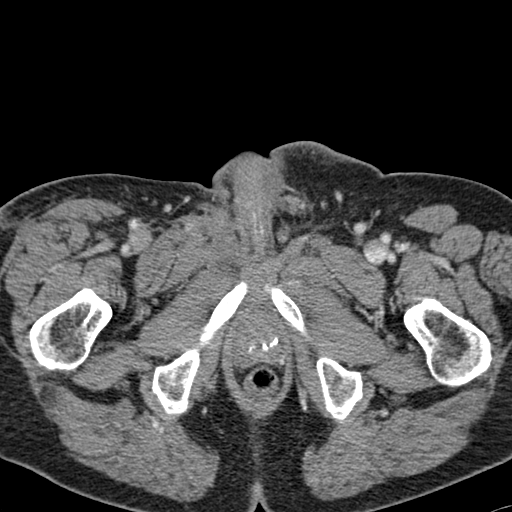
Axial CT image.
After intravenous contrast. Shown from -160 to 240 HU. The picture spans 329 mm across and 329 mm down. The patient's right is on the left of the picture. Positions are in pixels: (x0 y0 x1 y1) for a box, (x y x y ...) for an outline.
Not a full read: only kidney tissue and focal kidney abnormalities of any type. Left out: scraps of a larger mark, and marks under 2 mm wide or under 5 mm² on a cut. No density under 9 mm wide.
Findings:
The slice lies below the level of the kidneys, by about 19 cm; no kidney tissue is cut.